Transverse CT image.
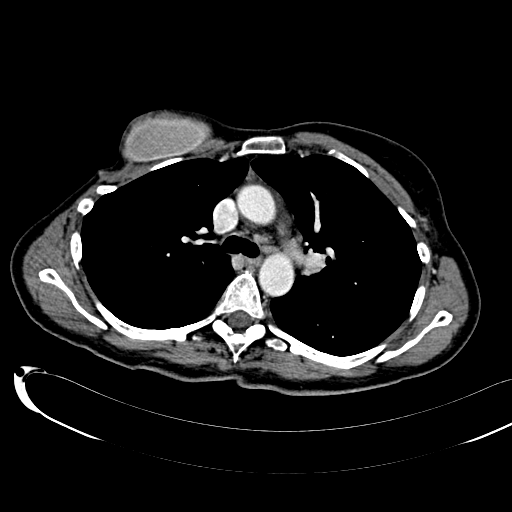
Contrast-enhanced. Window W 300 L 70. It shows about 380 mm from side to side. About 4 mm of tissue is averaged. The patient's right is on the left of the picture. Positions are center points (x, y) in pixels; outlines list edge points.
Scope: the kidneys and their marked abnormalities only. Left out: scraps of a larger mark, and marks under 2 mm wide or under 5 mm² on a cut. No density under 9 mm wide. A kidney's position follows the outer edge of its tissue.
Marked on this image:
No kidney is on this slice, which lies roughly 15 cm above the level of the kidneys.